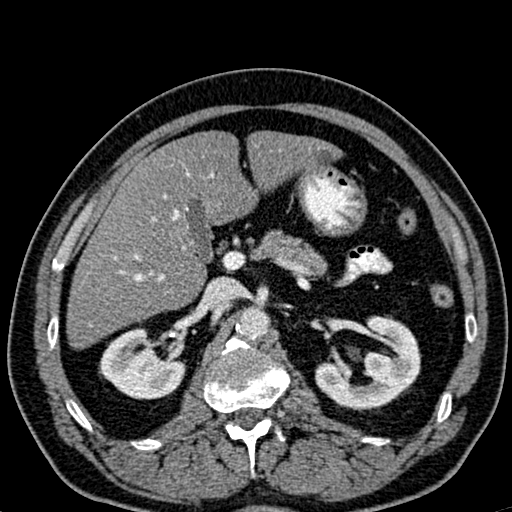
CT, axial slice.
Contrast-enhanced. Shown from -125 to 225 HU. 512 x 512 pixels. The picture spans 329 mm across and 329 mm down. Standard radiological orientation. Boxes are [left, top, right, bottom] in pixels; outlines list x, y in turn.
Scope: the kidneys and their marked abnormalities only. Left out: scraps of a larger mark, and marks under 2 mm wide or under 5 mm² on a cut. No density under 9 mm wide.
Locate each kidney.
Right kidney tissue: outline [141, 329, 146, 332, 149, 347, 163, 361, 165, 361, 168, 364, 179, 364, 184, 366, 184, 377, 181, 382, 177, 385, 176, 389, 171, 393, 157, 399, 139, 399, 131, 397, 122, 392, 117, 386, 107, 380, 102, 372, 101, 373, 101, 360, 104, 353, 110, 345, 123, 335, 129, 333, 130, 331]; the slice crosses its mid portion. Left kidney tissue: outline [373, 317, 388, 319, 385, 320, 399, 323, 399, 325, 410, 330, 412, 337, 416, 341, 420, 352, 420, 372, 418, 376, 414, 379, 414, 381, 411, 382, 411, 384, 405, 385, 408, 385, 401, 391, 401, 395, 398, 395, 390, 402, 387, 402, 382, 406, 375, 406, 369, 409, 348, 409, 343, 407, 322, 392, 318, 388, 318, 385, 315, 383, 314, 374, 321, 365, 328, 363, 338, 367, 340, 375, 352, 387, 363, 387, 373, 382, 371, 375, 366, 371, 366, 362, 368, 356, 371, 354, 377, 354, 388, 358, 398, 358, 400, 356, 401, 352, 397, 348, 397, 343, 392, 339, 375, 332, 370, 328, 370, 319], cut through its mid portion.
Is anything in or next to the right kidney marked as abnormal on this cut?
No. No focal abnormality is marked in the right kidney on this image.
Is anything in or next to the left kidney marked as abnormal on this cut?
No. No focal abnormality is marked in the left kidney on this image.